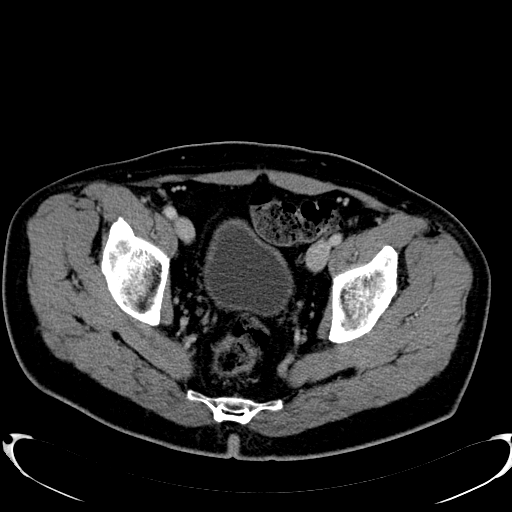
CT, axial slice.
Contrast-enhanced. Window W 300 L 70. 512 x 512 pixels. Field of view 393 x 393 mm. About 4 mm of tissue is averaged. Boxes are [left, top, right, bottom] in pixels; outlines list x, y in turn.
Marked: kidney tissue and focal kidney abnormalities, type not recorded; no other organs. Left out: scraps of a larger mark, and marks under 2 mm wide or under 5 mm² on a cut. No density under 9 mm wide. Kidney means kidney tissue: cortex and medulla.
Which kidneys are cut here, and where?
No kidney is on this slice, which lies about 13 cm below the level of the kidneys.
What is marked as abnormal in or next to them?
None.